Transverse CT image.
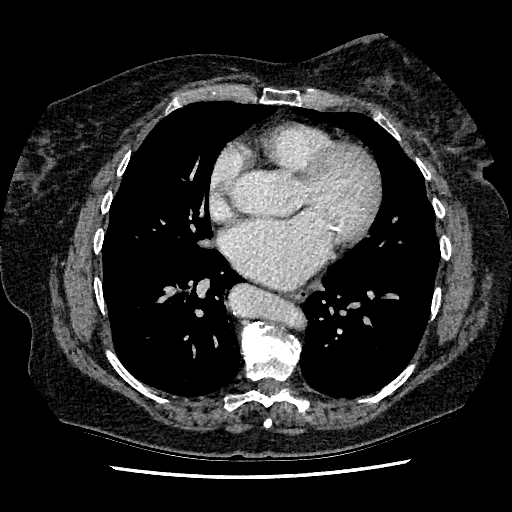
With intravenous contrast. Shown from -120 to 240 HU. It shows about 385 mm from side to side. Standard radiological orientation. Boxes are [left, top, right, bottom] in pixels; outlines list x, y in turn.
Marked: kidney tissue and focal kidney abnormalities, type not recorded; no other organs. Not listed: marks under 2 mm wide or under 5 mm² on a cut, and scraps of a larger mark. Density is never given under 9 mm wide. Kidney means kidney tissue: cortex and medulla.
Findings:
No kidney is on this slice, which lies about 5 cm above the level of the kidneys.